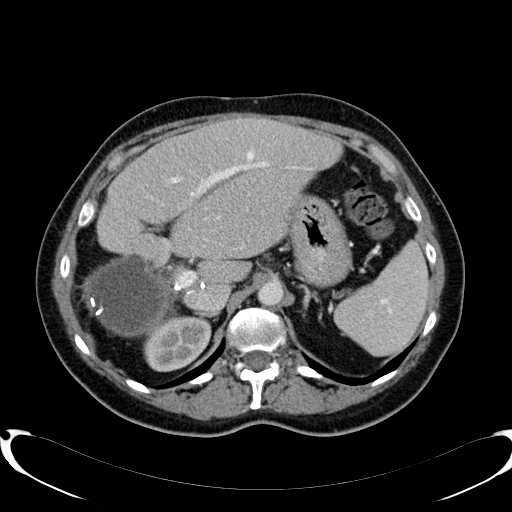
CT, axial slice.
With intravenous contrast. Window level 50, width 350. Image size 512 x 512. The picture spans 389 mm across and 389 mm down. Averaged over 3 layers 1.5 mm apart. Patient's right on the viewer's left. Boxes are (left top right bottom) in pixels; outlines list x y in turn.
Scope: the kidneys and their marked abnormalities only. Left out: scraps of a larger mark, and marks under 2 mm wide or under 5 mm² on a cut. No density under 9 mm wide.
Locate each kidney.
The right renal parenchyma is at (143 316 213 374), at the level of its upper pole. The left kidney is not seen on this cut.
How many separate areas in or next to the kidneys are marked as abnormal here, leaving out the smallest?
None.
No focal abnormality is marked in the right kidney on this image.